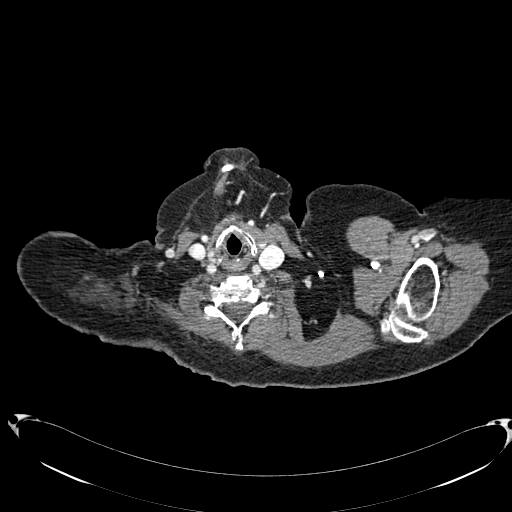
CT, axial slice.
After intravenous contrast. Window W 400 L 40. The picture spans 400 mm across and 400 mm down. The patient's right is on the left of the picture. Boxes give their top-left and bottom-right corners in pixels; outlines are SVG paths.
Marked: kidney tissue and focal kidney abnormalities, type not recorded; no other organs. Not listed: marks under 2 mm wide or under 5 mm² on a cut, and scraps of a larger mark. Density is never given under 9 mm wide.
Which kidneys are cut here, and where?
No kidney is on this slice, which lies about 28 cm above the level of the kidneys.
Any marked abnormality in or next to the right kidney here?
No.
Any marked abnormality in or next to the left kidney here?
No.